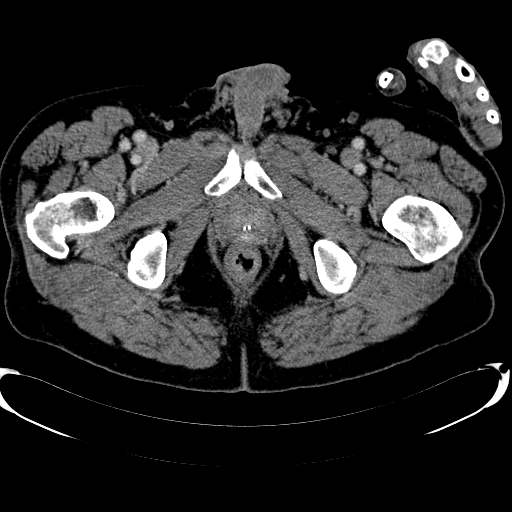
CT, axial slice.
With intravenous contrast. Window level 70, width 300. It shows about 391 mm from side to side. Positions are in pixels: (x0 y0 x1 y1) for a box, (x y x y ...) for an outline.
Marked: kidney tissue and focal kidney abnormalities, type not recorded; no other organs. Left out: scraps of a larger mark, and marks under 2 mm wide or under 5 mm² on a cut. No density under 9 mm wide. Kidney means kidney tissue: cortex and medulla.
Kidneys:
The slice lies below the level of the kidneys, by roughly 21 cm; no kidney tissue is cut.